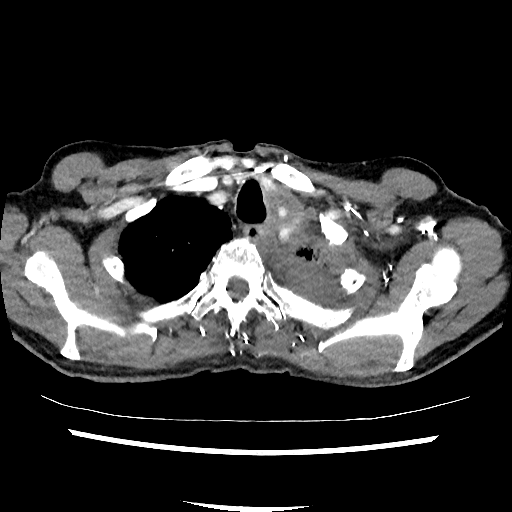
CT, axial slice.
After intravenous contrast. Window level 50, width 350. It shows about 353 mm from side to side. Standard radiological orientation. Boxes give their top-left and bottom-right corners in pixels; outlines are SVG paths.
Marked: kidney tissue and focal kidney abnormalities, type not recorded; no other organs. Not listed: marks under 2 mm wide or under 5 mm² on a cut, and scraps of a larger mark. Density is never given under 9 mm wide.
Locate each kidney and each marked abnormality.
The slice lies above the level of the kidneys, by about 21 cm; no kidney tissue is cut.